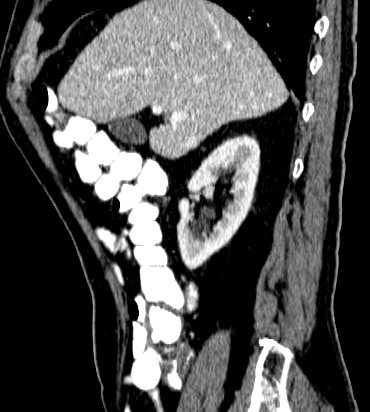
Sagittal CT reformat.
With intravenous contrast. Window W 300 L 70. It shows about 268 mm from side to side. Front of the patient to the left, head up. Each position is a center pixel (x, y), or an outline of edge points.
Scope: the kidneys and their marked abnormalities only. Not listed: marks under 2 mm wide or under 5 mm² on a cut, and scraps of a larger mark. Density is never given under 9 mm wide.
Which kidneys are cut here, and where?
Right kidney tissue: outline (241, 135) (248, 135) (251, 137) (260, 147) (260, 166) (259, 171) (257, 173) (256, 188) (253, 194) (250, 209) (241, 226) (226, 246) (222, 248) (219, 252) (214, 253) (198, 269) (187, 269) (182, 259) (182, 254) (180, 252) (180, 247) (177, 238) (177, 226) (181, 218) (182, 213) (179, 207) (182, 202) (182, 199) (188, 199) (190, 201) (190, 224) (192, 230) (199, 238) (201, 236) (207, 236) (219, 222) (222, 213) (234, 198) (234, 176) (237, 171) (222, 170) (215, 184) (204, 188) (198, 194) (194, 194) (188, 190) (188, 183) (195, 172) (198, 170) (198, 168) (218, 147) (220, 147) (223, 143) (230, 139) (239, 137).
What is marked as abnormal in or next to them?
No focal abnormality is marked in the right kidney on this image.